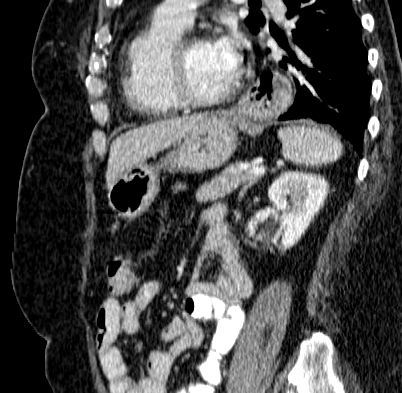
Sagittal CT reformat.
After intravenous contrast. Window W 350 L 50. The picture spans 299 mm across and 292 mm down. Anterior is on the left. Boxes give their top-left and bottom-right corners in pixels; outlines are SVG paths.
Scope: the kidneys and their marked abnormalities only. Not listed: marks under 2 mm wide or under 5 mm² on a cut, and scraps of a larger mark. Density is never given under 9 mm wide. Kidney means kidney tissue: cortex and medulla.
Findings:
Left kidney tissue: x1=267 y1=169 x2=330 y2=250.
No focal abnormality is marked in the left kidney on this image.